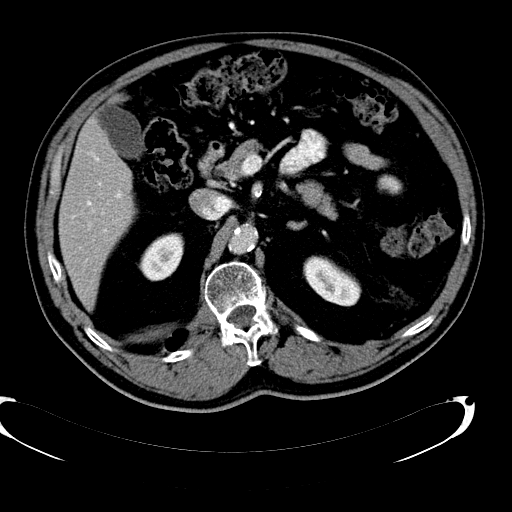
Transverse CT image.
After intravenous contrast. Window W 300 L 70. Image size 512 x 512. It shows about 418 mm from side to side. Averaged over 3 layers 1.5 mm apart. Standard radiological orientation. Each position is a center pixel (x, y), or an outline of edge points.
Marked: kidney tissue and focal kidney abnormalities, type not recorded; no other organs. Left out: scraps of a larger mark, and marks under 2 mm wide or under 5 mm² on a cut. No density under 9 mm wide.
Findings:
Right kidney tissue: outline (168, 235) (178, 235) (183, 240) (183, 256) (181, 257) (178, 267) (170, 276) (159, 280) (151, 280) (146, 277) (146, 275) (142, 271) (142, 258) (145, 255) (148, 247) (154, 241); the slice crosses its upper pole. Left kidney tissue: outline (311, 257) (325, 258) (326, 260) (332, 262) (342, 271) (347, 273) (358, 283) (360, 293) (359, 299) (356, 301) (355, 304) (352, 306) (342, 306) (332, 303) (331, 301) (323, 299) (319, 294) (315, 292) (310, 284) (307, 282) (304, 268) (306, 261); the slice crosses its upper pole.
No lesion is recorded in either kidney on this cut.